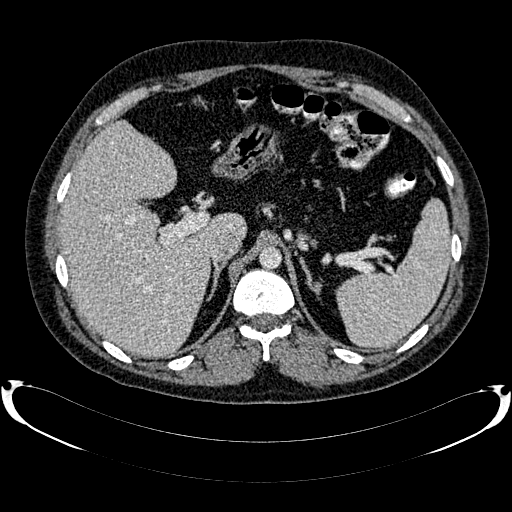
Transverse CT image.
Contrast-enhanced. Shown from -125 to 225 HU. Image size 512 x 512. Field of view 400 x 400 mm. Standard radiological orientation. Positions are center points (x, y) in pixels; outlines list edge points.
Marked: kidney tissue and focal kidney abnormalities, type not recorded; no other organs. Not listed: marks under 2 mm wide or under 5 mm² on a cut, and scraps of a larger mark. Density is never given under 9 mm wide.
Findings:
No kidney is on this slice, which lies less than 3 cm above the level of the kidneys.